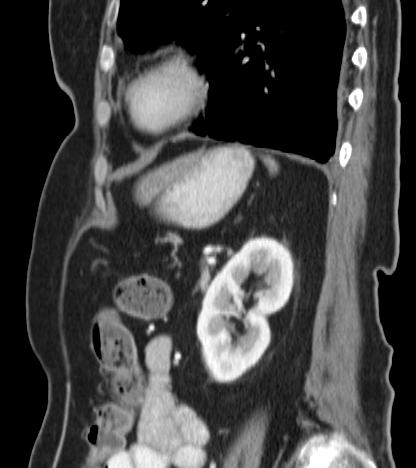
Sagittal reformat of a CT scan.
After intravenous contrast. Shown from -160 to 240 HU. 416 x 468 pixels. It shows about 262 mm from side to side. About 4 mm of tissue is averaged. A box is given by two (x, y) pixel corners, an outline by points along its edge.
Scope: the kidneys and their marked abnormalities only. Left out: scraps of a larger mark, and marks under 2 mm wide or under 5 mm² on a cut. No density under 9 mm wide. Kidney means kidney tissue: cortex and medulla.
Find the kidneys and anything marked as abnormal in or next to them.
Left kidney tissue: outline (259, 236) (274, 238) (290, 254) (290, 259) (293, 264) (293, 285) (290, 291) (290, 297) (283, 307) (265, 316) (271, 330) (271, 337) (268, 346) (256, 363) (239, 378) (229, 381) (222, 381) (214, 377) (207, 365) (204, 349) (197, 332) (199, 317) (202, 311) (204, 300) (211, 284) (216, 277) (224, 269) (228, 262) (241, 251) (249, 240) (252, 240).
The left kidney shows no marked abnormality here.